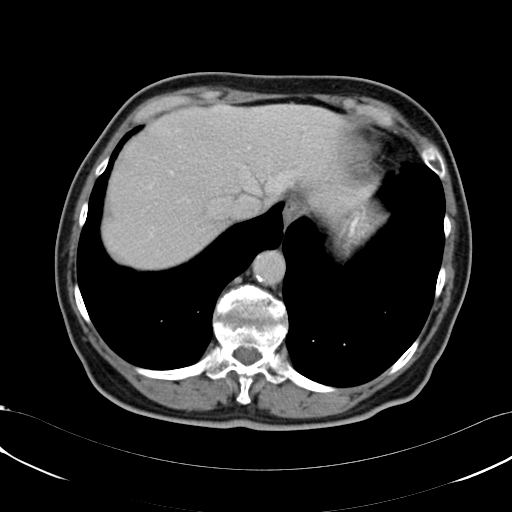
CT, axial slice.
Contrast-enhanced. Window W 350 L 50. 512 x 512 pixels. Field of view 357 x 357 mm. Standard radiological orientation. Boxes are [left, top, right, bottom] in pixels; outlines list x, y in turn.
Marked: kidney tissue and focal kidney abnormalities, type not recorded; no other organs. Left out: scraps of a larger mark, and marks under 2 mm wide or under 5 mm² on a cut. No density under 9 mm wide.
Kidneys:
This slice is roughly 6 cm above the level of the kidneys and shows no kidney.